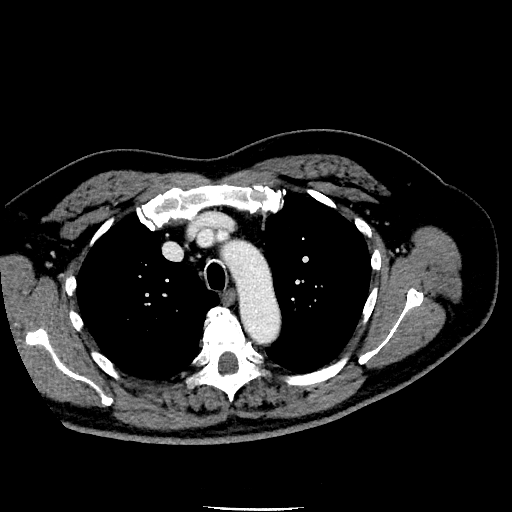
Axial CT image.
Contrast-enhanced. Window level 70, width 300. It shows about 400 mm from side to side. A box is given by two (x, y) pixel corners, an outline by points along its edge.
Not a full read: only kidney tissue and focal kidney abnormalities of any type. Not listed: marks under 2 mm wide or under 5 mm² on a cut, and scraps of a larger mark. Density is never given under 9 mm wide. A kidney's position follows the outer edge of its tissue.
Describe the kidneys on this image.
No kidney is on this slice, which lies roughly 18 cm above the level of the kidney.